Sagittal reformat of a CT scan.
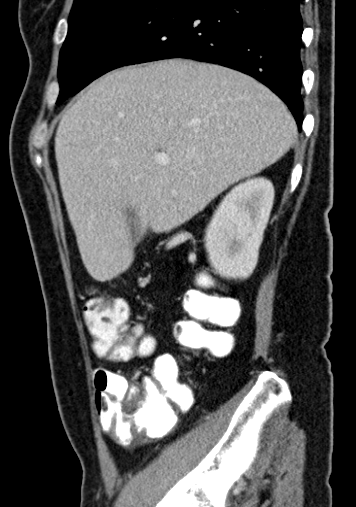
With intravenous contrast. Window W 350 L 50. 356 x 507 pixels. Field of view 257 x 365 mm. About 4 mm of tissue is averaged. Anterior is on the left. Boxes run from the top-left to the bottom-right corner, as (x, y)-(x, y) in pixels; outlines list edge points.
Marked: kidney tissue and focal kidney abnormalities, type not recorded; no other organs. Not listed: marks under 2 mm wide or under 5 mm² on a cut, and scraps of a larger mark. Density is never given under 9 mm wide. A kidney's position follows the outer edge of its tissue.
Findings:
The right renal parenchyma is at (202, 175)-(277, 282).